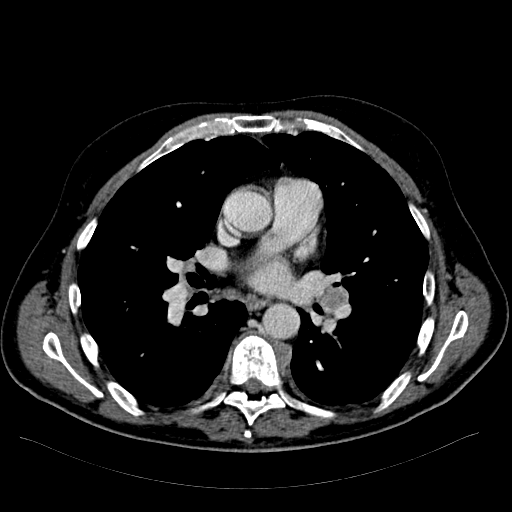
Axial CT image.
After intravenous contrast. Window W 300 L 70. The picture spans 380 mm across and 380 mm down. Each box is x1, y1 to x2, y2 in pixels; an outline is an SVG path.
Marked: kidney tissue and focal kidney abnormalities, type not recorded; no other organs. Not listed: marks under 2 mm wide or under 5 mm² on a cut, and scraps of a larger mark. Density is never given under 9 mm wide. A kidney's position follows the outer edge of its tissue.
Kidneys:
This slice is roughly 14 cm above the level of the kidneys and shows no kidney.